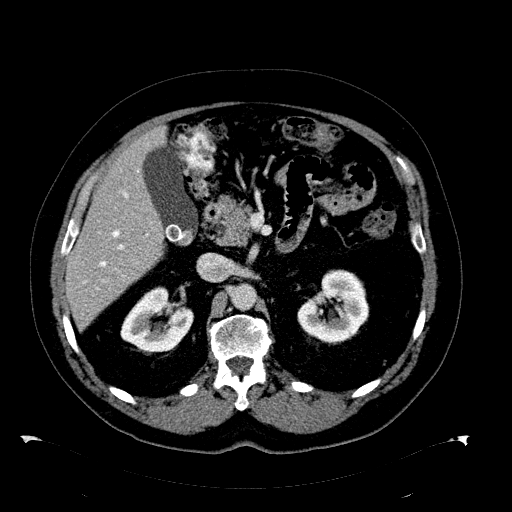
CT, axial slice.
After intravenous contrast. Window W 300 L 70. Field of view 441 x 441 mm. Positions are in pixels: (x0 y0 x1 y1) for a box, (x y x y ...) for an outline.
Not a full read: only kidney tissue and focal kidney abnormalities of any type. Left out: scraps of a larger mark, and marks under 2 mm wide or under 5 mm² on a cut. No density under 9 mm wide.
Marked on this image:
Right kidney (119 286 195 354). Left kidney tissue: (295 269 371 344).
No focal abnormality is marked in either kidney on this image.